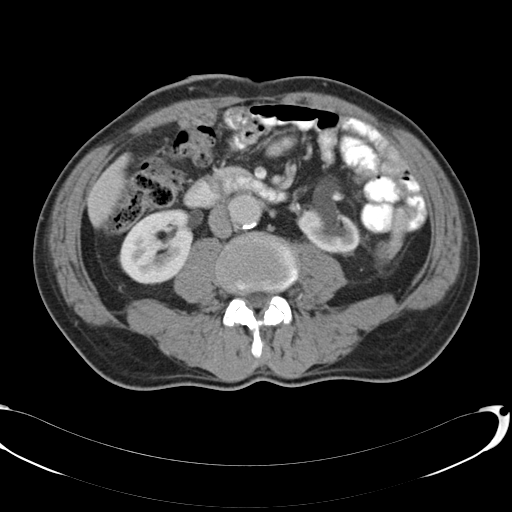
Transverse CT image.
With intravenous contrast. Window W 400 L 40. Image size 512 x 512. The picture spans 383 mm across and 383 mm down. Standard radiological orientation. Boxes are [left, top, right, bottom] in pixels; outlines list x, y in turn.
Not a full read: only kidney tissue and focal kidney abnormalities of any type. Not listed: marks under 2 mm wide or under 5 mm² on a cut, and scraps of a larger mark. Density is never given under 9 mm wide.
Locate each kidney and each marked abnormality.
Right kidney [118, 209, 195, 285]. Left kidney [297, 208, 361, 255].
No focal abnormality is marked in either kidney on this image.